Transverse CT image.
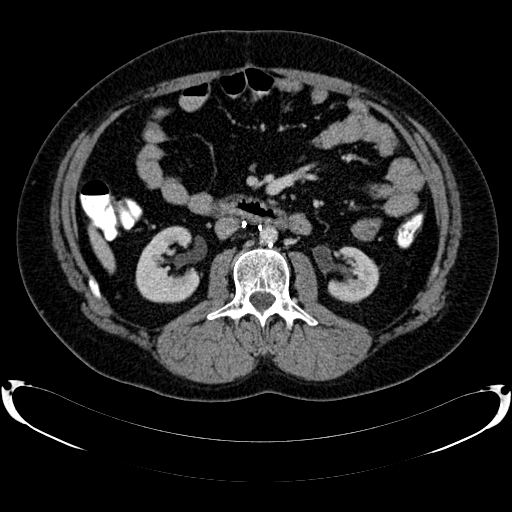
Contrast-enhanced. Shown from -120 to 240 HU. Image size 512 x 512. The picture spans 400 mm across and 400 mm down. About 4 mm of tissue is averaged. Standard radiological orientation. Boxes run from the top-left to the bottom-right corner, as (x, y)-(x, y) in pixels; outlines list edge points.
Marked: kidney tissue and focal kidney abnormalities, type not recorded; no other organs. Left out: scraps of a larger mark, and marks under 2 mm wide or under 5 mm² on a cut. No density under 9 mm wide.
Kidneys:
Right kidney (135, 224)-(200, 304), cut through its middle third. The left renal parenchyma is at (326, 245)-(381, 304).
No lesion is recorded in either kidney on this cut.